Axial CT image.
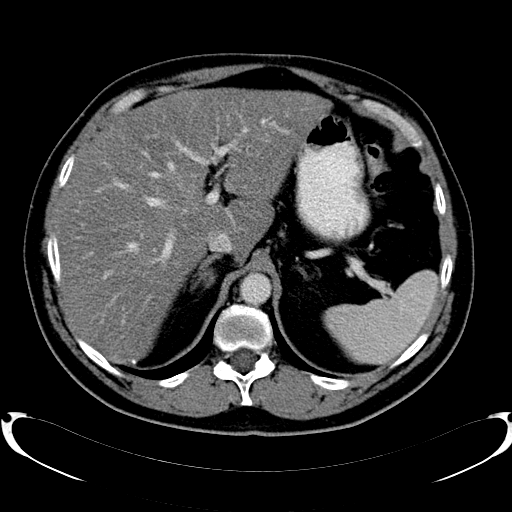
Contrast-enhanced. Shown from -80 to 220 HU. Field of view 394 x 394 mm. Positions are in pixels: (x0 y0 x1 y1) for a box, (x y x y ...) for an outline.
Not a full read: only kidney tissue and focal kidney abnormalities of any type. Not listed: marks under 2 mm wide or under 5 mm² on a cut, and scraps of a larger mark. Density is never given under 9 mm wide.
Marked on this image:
The slice lies above the level of the kidneys, by less than 3 cm; no kidney tissue is cut.